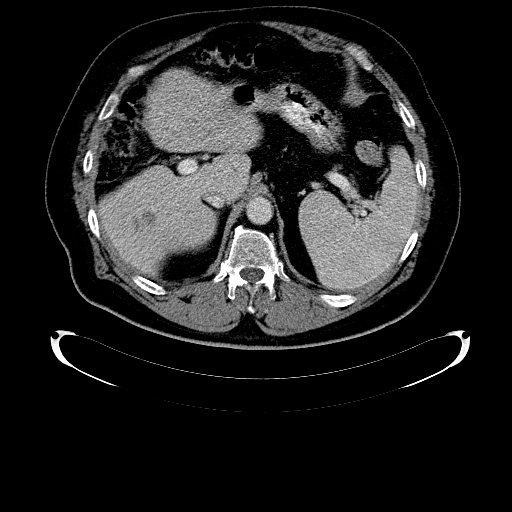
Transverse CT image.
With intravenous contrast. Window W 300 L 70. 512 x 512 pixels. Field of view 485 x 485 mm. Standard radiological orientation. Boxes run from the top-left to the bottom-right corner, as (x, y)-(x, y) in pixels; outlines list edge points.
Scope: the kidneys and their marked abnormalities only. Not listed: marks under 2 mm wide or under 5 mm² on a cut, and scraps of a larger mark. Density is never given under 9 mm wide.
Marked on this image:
The slice lies above the level of the kidneys, by less than 3 cm; no kidney tissue is cut.